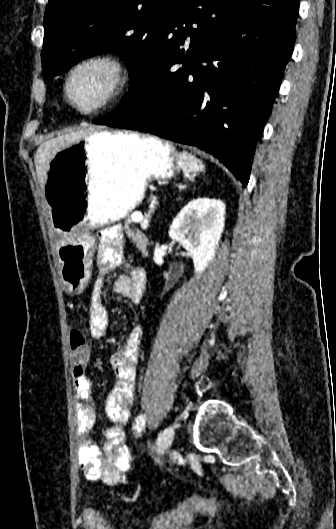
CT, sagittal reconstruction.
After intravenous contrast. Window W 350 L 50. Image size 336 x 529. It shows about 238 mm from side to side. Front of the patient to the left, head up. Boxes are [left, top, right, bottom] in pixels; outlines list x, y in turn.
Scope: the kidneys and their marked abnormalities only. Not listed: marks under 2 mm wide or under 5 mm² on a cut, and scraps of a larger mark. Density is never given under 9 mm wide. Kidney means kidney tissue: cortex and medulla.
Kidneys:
Left kidney [168, 196, 226, 271].
No focal lesion is recorded in the left kidney on this cut.